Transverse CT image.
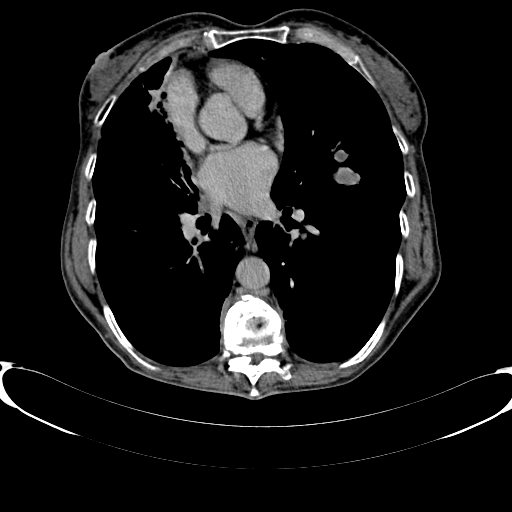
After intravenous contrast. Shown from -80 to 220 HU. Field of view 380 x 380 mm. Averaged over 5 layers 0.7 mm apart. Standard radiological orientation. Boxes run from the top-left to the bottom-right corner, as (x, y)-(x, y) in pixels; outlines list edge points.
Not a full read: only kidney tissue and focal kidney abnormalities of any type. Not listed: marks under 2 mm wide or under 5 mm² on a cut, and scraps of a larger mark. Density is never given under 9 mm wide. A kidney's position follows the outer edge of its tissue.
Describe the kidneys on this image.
This slice is roughly 7 cm above the level of the kidneys and shows no kidney.